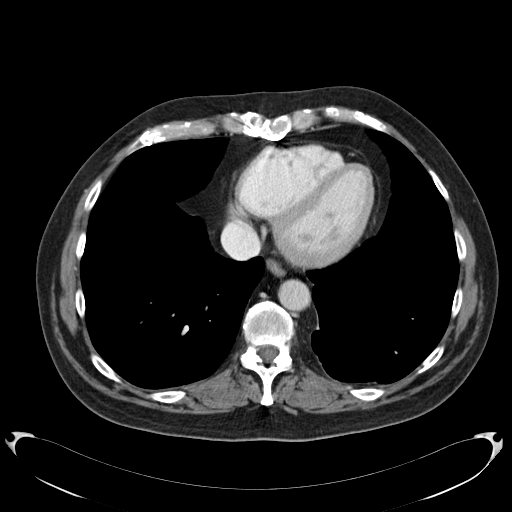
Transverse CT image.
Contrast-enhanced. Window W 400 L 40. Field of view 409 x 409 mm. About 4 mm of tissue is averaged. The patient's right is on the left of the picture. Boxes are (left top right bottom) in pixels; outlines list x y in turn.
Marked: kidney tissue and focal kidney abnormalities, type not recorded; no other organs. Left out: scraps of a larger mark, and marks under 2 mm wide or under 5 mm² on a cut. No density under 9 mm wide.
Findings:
No kidney is on this slice, which lies roughly 4 cm above the level of the kidneys.